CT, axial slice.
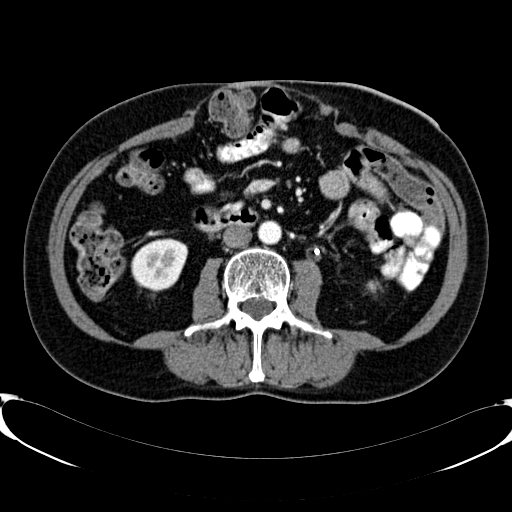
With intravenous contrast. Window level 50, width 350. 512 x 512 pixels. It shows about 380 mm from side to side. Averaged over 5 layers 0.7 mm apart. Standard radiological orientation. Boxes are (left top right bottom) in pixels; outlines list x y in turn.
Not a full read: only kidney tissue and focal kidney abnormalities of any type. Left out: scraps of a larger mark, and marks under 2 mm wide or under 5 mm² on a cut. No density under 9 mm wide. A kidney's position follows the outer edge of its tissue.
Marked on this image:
Right kidney tissue: outline (159 240 174 240 186 245 187 257 177 282 173 284 171 287 157 291 152 290 151 288 141 286 137 282 136 277 133 274 133 260 135 259 137 252 141 248 153 243 154 241), at the level of its lower pole. The left kidney is not seen on this cut.
The right kidney shows no marked focal abnormality here.